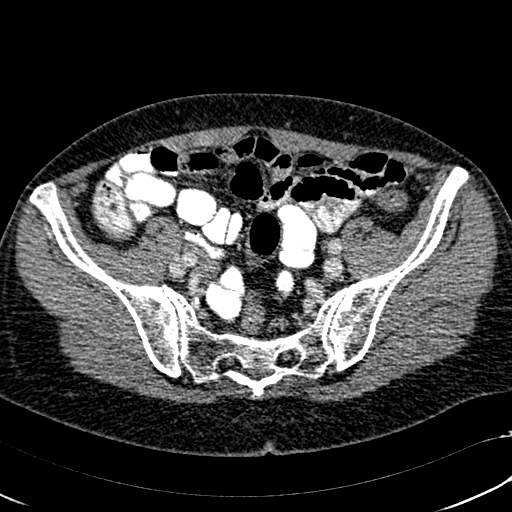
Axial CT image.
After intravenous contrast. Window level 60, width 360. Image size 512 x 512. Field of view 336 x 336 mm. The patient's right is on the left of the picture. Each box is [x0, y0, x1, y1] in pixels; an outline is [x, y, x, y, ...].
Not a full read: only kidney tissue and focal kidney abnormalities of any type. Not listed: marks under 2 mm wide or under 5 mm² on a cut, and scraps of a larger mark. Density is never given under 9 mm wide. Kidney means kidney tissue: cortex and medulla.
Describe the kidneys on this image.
This slice is roughly 9 cm below the level of the kidneys and shows no kidney.